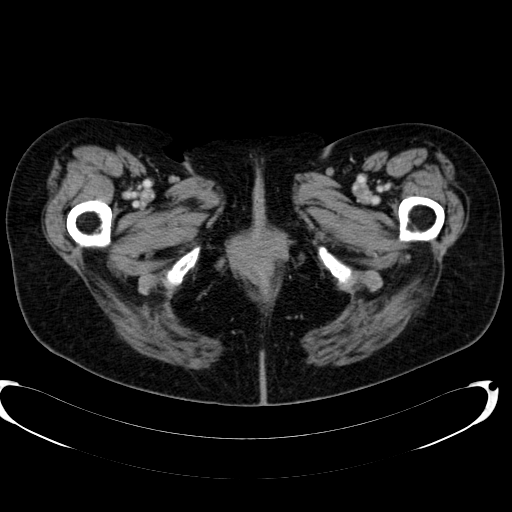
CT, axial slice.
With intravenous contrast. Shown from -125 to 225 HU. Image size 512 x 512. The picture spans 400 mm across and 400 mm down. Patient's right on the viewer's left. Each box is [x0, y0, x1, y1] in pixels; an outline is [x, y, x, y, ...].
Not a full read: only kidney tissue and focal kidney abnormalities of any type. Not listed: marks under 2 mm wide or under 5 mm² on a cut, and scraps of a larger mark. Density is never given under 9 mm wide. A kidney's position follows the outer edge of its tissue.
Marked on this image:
This slice is about 20 cm below the level of the kidneys and shows no kidney.